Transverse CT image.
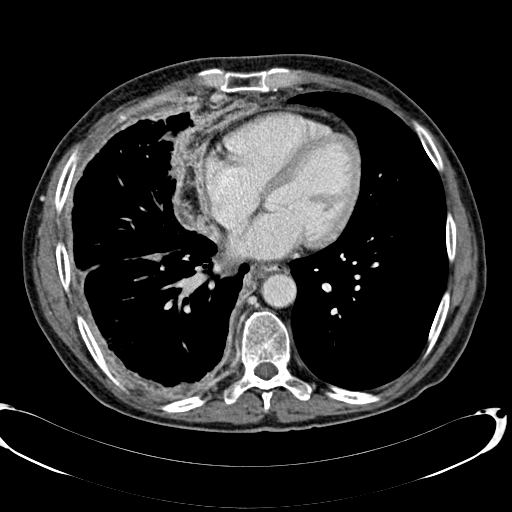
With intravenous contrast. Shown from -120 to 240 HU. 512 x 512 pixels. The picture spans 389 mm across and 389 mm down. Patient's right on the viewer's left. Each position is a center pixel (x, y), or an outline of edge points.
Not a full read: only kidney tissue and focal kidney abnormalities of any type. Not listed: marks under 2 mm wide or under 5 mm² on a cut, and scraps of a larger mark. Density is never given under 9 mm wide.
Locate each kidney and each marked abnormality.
No kidney is on this slice, which lies about 9 cm above the level of the kidney.